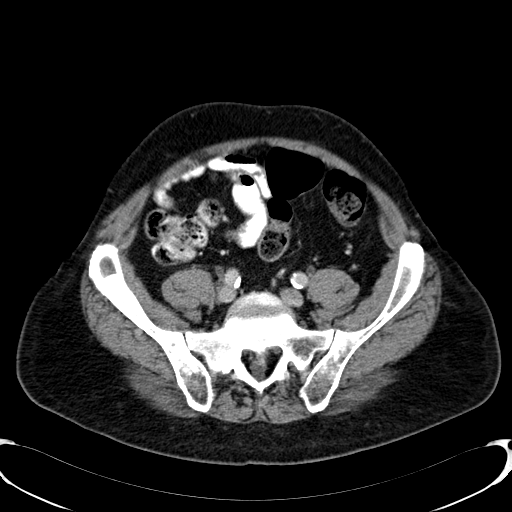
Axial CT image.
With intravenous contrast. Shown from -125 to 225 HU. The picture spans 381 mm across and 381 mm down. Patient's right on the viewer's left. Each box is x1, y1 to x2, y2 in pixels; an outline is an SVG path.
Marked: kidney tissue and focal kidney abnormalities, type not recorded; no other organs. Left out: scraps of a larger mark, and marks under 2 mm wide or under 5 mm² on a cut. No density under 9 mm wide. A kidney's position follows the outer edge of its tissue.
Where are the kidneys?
This slice is about 8 cm below the level of the kidneys and shows no kidney.
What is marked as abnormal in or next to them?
None.